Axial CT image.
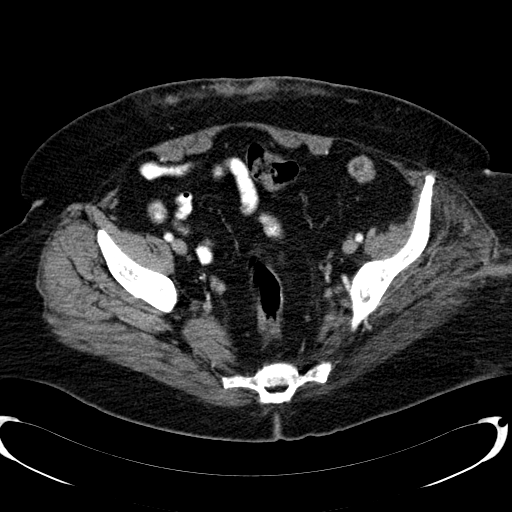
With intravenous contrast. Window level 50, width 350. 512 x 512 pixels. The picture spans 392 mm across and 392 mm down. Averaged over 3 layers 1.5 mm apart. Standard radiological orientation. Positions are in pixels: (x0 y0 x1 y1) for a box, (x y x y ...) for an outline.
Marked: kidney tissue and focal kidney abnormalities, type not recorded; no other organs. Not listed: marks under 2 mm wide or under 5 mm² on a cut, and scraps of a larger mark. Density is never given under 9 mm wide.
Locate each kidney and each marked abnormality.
The slice lies below the level of the kidneys, by about 13 cm; no kidney tissue is cut.